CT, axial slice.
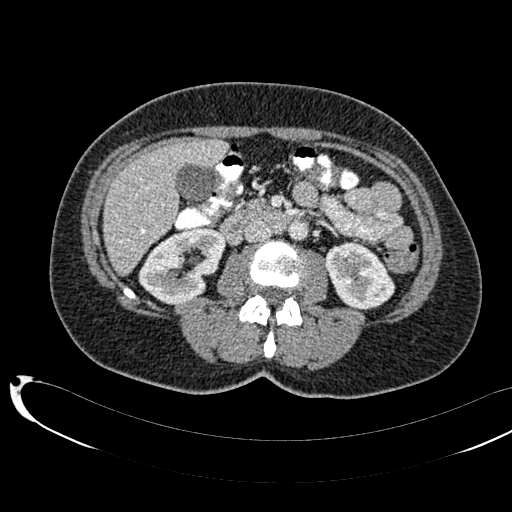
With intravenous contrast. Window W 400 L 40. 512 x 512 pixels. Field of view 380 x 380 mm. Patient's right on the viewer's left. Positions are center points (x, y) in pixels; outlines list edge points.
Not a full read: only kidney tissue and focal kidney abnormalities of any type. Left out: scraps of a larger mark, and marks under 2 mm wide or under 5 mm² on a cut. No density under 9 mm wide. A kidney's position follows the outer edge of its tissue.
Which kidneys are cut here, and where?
Right kidney tissue: outline (194, 229) (211, 229) (217, 231) (216, 232) (220, 234) (225, 240) (224, 252) (217, 265) (211, 273) (207, 274) (203, 278) (205, 286) (203, 292) (192, 299) (175, 303) (164, 301) (148, 292) (140, 283) (140, 270) (149, 255) (160, 244) (171, 237) (183, 233) (184, 231) (191, 231). Left kidney tissue: outline (344, 244) (354, 244) (366, 247) (377, 257) (394, 285) (394, 292) (389, 299) (376, 307) (367, 308) (355, 307) (344, 302) (340, 298) (326, 266) (326, 258) (328, 253) (333, 248) (341, 247), at the level of its lower pole.
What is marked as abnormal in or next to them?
No focal abnormality is marked in either kidney on this image.